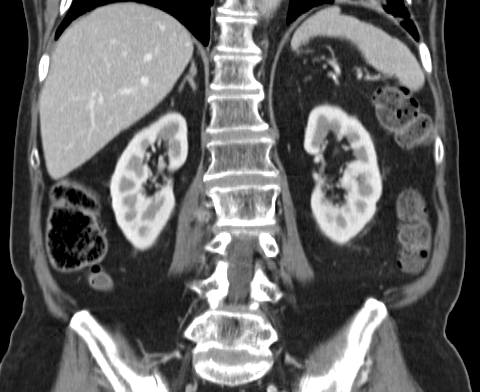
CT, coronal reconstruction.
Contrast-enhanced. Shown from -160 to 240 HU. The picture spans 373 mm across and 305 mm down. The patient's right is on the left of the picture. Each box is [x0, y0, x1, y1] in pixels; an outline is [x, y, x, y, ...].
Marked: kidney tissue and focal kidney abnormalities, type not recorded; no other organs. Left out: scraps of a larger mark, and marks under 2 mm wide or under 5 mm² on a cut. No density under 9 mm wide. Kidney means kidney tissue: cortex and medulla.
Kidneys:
The right renal parenchyma is at [109, 110, 190, 252]. Left kidney [302, 102, 384, 246].
No focal abnormality is recorded in either kidney on this cut.